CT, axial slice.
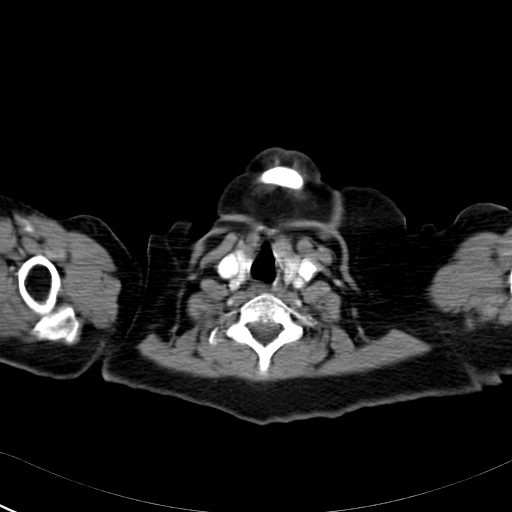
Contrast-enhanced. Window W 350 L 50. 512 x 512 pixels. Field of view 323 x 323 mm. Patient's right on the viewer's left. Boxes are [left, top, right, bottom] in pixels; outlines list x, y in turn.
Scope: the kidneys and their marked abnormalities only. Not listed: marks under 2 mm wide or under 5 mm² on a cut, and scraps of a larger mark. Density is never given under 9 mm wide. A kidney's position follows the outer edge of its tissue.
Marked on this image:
The slice lies above the level of the kidneys, by roughly 28 cm; no kidney tissue is cut.